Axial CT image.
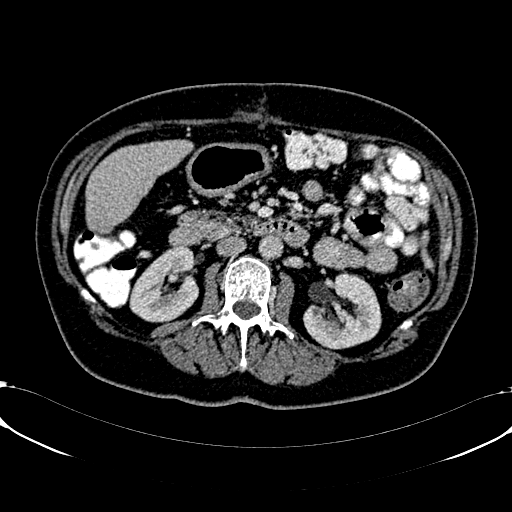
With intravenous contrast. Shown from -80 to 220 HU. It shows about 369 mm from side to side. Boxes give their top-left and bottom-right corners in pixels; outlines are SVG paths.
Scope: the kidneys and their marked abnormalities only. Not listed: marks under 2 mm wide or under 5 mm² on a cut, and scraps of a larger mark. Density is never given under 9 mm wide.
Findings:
Right kidney x1=128 y1=245 x2=201 y2=324. The left renal parenchyma is at x1=301 y1=271 x2=383 y2=352, at the level of its interpolar region.
Focal lesion of the left kidney, medial part, 6 mm, at x1=312 y1=307 x2=319 y2=317.
The right kidney shows no marked focal lesion here.